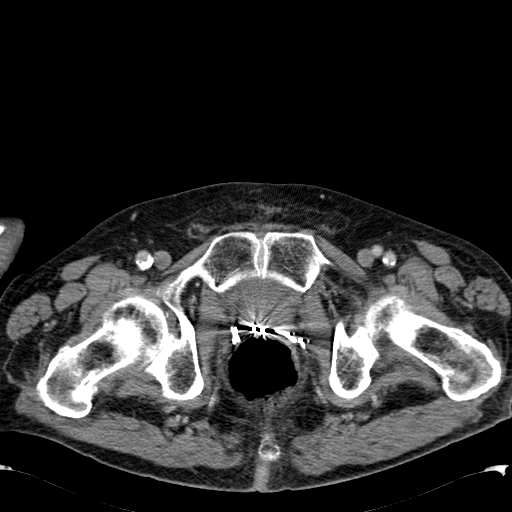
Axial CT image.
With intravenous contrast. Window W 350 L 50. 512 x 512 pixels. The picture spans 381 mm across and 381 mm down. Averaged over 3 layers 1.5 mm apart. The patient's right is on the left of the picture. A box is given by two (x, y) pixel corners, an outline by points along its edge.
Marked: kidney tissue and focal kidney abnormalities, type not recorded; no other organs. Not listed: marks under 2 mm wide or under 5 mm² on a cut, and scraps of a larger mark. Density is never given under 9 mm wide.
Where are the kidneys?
No kidney is on this slice, which lies about 21 cm below the level of the kidneys.
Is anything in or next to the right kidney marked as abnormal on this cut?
No.
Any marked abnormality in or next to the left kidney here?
No.